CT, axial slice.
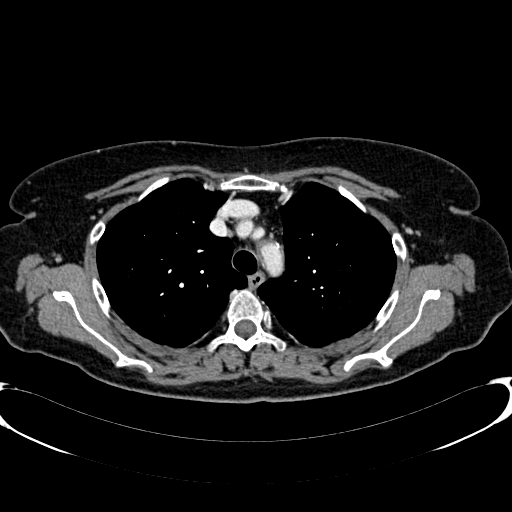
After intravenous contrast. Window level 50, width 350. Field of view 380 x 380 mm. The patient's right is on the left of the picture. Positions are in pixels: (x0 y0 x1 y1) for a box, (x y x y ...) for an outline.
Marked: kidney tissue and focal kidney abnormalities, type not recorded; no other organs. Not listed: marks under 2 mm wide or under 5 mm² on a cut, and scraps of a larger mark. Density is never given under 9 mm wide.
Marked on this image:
This slice is roughly 21 cm above the level of the kidney and shows no kidney.